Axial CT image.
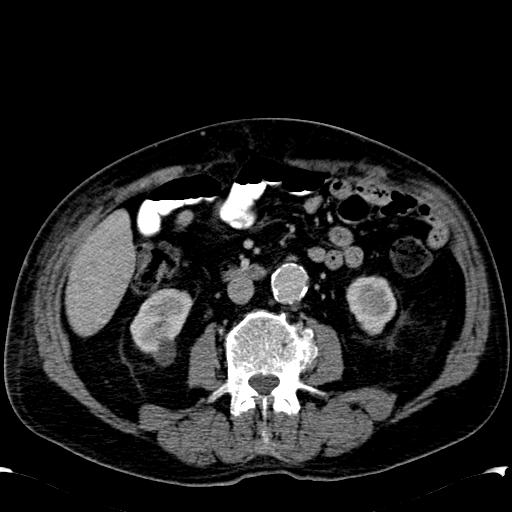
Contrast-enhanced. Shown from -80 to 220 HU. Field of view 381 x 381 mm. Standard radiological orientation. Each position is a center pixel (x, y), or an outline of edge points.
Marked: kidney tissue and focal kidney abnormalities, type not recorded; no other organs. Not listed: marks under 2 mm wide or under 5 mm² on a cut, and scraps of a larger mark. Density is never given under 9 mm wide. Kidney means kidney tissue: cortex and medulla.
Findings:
Right kidney tissue: outline (162, 289) (174, 289) (188, 294) (191, 299) (191, 309) (174, 342) (166, 344) (156, 353) (154, 359) (149, 354) (142, 353) (135, 347) (131, 335) (131, 325) (141, 306) (152, 295) (161, 291); the slice crosses its lower pole. Left kidney tissue: outline (375, 276) (382, 277) (388, 282) (393, 292) (397, 307) (394, 315) (391, 320) (384, 326) (382, 332) (369, 334) (359, 325) (356, 317) (350, 310) (346, 299) (346, 292) (350, 285) (359, 277) (366, 278), cut through its lower pole.
[{"finding": "abnormality", "kidney": "right", "site": "posterior part", "size": "21 mm", "density": "average density 20 HU, close to water in density, lower than the kidney tissue beside it (about 95 HU)", "location": "center (165, 354)"}]